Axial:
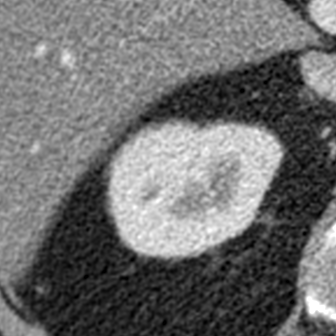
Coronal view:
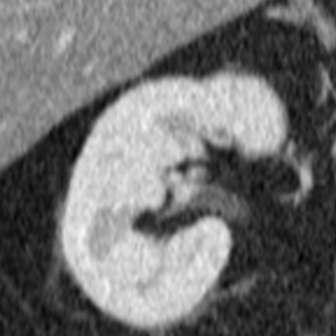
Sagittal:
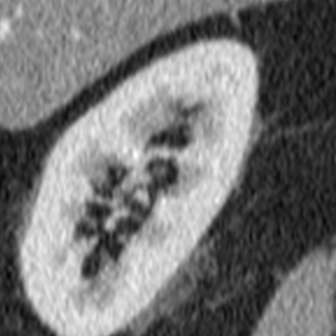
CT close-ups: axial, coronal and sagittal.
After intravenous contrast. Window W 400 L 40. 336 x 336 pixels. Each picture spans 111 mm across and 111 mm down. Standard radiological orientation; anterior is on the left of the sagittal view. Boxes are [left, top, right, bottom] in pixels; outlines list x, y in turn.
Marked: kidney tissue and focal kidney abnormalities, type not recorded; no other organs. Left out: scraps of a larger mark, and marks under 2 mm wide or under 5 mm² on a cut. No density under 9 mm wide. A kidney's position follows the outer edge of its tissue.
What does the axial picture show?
Right kidney tissue: [104, 118, 286, 261], cut through its upper pole.
No focal abnormality is marked in the right kidney on this image.
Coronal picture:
Right kidney [55, 67, 291, 330].
No focal abnormality is marked in the right kidney on this image.
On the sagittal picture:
Right kidney tissue: [16, 35, 262, 335].
The right kidney shows no marked focal lesion here.